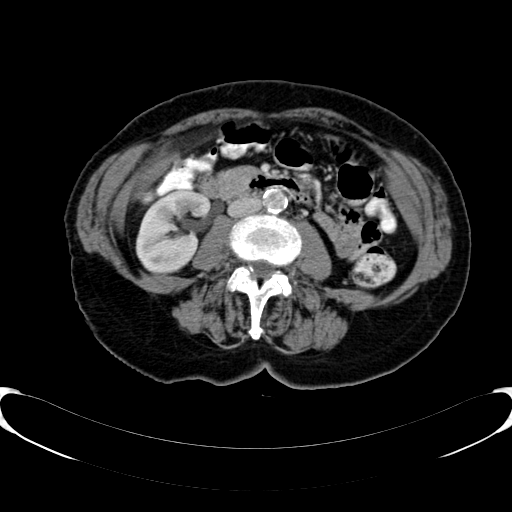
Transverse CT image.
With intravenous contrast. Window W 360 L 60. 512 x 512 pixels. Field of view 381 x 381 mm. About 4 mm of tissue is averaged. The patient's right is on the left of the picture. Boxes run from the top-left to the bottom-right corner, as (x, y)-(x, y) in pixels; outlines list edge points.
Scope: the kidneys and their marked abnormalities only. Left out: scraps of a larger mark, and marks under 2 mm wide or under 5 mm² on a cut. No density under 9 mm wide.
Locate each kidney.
Right kidney (134, 188)-(212, 274); the slice crosses its mid portion. The left kidney is not seen on this cut.
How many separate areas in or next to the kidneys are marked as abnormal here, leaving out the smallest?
None.
The right kidney shows no marked focal abnormality here.